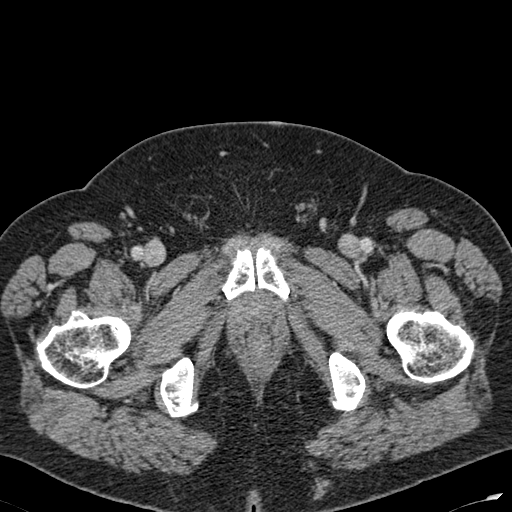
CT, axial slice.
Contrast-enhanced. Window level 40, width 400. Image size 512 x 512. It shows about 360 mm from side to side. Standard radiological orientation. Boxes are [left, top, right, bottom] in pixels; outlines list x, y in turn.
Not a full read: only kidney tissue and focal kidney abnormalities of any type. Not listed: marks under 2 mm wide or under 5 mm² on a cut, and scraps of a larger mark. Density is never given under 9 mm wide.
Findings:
The slice lies below the level of the kidneys, by about 22 cm; no kidney tissue is cut.